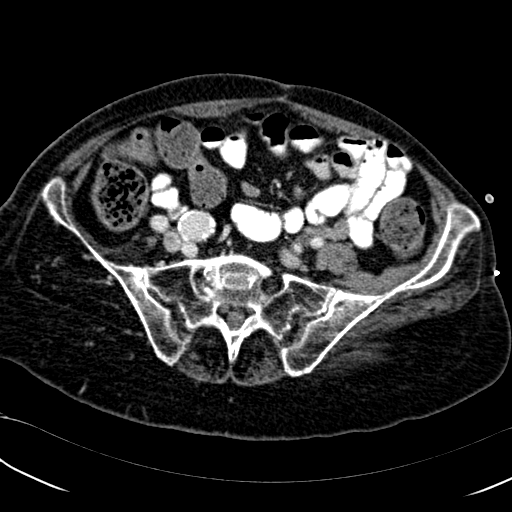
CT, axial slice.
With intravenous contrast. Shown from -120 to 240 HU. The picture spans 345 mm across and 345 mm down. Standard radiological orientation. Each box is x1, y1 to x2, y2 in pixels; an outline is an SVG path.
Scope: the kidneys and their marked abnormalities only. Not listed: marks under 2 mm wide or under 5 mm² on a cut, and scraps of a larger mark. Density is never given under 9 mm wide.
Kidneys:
This slice is roughly 9 cm below the level of the kidney and shows no kidney.